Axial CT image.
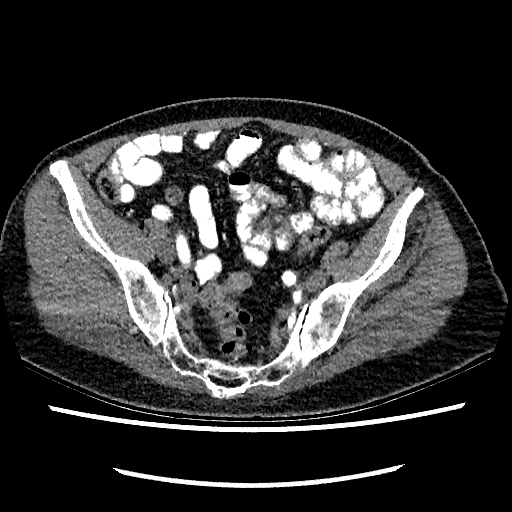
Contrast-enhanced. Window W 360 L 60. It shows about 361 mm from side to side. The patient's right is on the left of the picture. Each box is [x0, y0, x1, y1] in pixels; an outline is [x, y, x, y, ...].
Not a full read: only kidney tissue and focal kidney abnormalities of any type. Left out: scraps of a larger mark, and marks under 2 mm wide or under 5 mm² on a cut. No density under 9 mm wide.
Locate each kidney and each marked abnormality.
The slice lies below the level of the kidneys, by roughly 7 cm; no kidney tissue is cut.